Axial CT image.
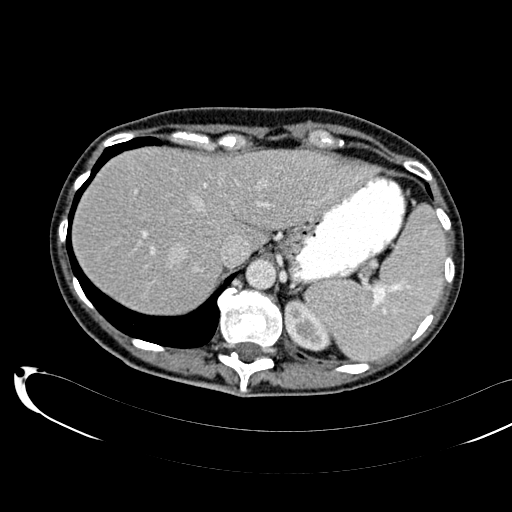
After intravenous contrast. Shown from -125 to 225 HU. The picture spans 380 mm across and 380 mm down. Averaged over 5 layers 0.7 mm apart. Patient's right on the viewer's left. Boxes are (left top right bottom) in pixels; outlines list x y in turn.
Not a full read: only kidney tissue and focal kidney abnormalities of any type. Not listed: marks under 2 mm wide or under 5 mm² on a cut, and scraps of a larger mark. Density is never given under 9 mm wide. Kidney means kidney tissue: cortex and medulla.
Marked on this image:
The right kidney is not seen on this cut. Left kidney (283 298 332 352), cut through its upper pole.
The left kidney shows no marked focal abnormality here.